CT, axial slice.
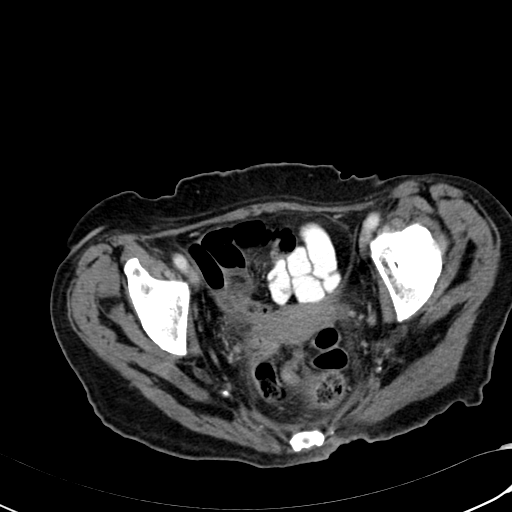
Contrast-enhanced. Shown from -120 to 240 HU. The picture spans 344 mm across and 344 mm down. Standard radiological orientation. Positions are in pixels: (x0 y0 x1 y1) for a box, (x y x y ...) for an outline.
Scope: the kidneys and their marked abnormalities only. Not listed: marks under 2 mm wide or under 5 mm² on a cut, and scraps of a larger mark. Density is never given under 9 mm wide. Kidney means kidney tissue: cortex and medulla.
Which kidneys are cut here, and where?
The slice lies below the level of the kidneys, by roughly 14 cm; no kidney tissue is cut.
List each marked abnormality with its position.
None.